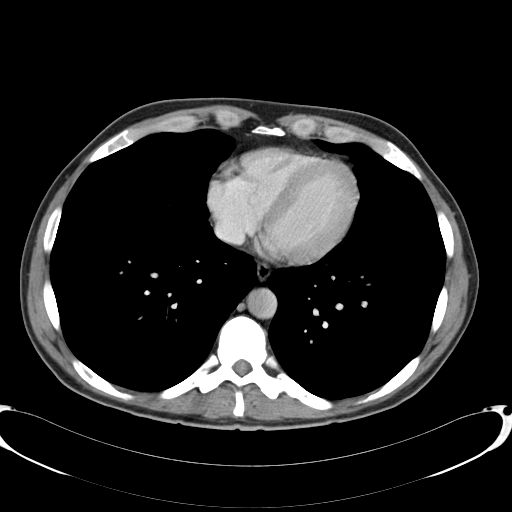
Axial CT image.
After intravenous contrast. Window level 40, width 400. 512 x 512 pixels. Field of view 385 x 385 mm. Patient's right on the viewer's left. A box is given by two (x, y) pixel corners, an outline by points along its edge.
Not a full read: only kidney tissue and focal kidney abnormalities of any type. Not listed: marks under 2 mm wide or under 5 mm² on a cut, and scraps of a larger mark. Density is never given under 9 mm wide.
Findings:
The slice lies above the level of the kidneys, by roughly 9 cm; no kidney tissue is cut.